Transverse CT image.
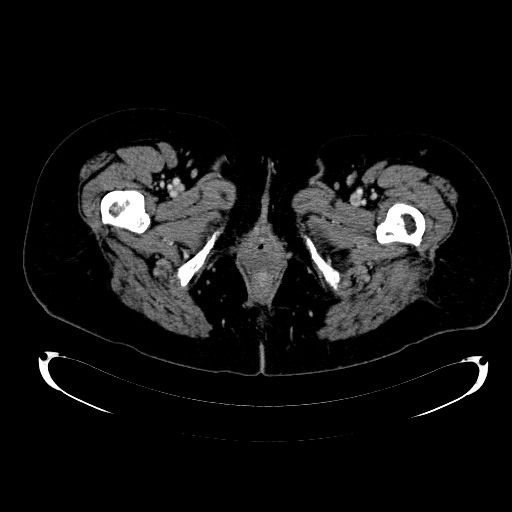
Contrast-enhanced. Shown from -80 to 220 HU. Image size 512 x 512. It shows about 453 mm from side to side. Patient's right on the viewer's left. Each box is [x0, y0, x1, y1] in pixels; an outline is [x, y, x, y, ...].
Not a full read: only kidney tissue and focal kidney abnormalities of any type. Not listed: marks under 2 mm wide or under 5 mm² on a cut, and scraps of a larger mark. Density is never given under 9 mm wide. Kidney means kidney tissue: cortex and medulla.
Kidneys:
This slice is roughly 22 cm below the level of the kidneys and shows no kidney.